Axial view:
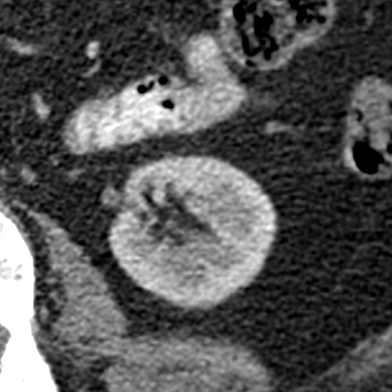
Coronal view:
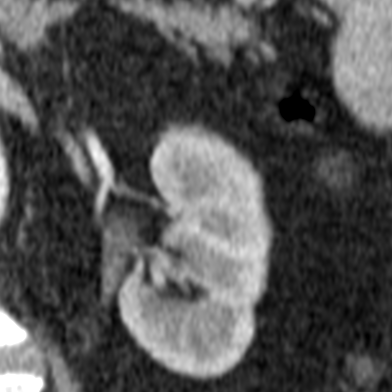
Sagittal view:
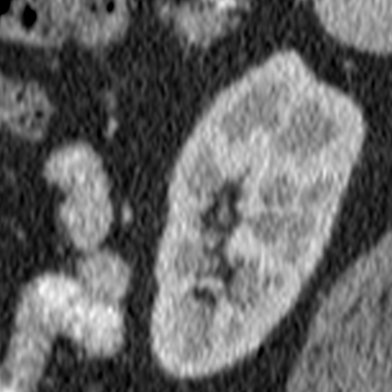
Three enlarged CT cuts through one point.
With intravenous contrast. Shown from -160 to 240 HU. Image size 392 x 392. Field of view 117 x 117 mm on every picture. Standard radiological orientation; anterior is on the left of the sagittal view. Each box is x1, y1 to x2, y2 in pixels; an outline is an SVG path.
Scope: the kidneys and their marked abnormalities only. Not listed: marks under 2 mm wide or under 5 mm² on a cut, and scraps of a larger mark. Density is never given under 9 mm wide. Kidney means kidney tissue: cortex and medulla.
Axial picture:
Left kidney tissue: x1=110 y1=153 x2=277 y2=307.
The left kidney shows no marked lesion here.
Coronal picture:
Left kidney x1=115 y1=124 x2=279 y2=382.
No lesion is recorded in the left kidney on this cut.
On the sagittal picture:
Left kidney x1=146 y1=47 x2=368 y2=382.
No focal abnormality is marked in the left kidney on this image.